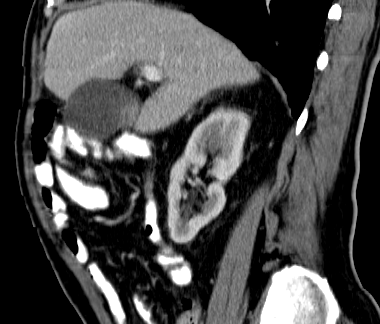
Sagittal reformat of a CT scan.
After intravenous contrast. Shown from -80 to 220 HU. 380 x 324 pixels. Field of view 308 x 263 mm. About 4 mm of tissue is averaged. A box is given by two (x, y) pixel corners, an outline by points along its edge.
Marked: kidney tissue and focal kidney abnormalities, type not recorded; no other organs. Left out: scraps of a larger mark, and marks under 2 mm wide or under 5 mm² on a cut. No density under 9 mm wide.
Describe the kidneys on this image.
Right kidney tissue: (166, 107)-(252, 246).